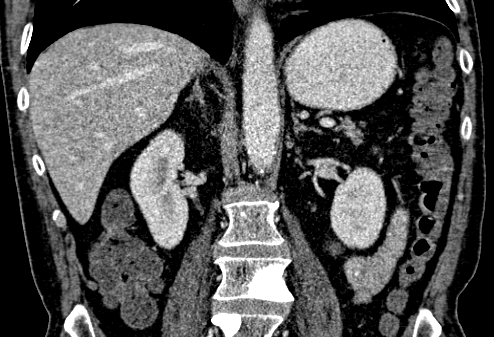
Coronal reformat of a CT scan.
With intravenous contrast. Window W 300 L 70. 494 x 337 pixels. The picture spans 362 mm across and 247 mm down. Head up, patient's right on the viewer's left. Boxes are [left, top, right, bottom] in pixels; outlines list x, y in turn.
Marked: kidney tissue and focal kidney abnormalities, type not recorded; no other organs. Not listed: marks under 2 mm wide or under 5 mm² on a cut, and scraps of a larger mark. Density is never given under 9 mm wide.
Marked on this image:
Right kidney tissue: outline [167, 130, 177, 133, 184, 144, 185, 155, 180, 167, 177, 170, 177, 173, 179, 186, 188, 202, 189, 208, 188, 220, 183, 235, 178, 244, 172, 248, 166, 248, 156, 241, 151, 233, 142, 209, 137, 204, 130, 187, 131, 170, 136, 164, 138, 157, 158, 135]. Left kidney tissue: outline [357, 169, 370, 169, 379, 176, 383, 184, 383, 190, 387, 200, 385, 218, 381, 233, 370, 246, 363, 249, 355, 249, 346, 246, 335, 233, 330, 221, 330, 216, 332, 213, 332, 203, 337, 186, 343, 182, 352, 171].
No focal abnormality is recorded in either kidney on this cut.